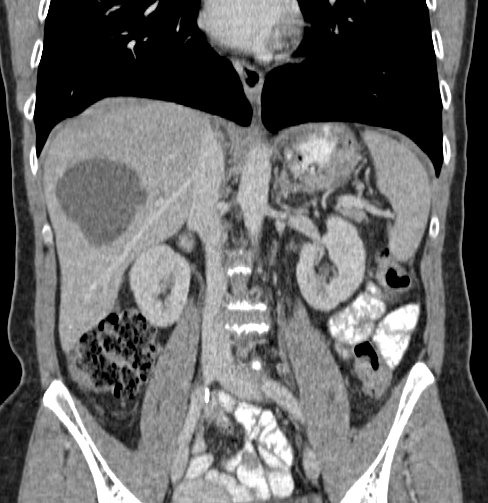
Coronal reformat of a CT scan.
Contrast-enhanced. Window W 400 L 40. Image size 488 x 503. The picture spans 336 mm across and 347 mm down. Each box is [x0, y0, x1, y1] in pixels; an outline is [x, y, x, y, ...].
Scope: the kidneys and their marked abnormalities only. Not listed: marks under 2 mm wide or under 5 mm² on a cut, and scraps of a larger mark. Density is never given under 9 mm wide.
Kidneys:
The right renal parenchyma is at [129, 244, 193, 328]. Left kidney [295, 216, 367, 313].
No focal abnormality is recorded in either kidney on this cut.